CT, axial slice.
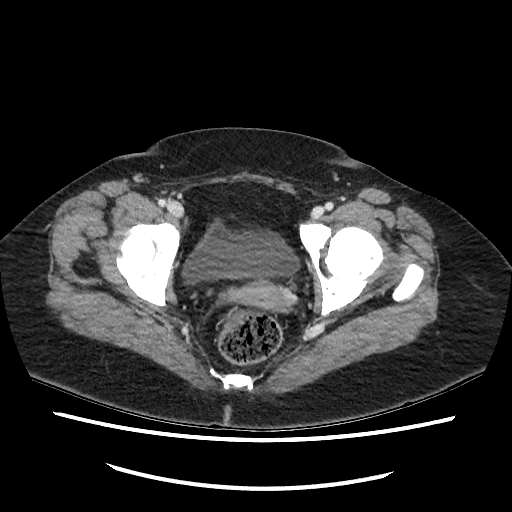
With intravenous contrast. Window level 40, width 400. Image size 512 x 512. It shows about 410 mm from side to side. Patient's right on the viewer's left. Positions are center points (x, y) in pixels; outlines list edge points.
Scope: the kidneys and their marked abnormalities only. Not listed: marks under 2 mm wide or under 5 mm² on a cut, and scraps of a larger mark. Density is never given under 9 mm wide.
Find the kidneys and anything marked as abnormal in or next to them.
No kidney is on this slice, which lies roughly 12 cm below the level of the kidneys.